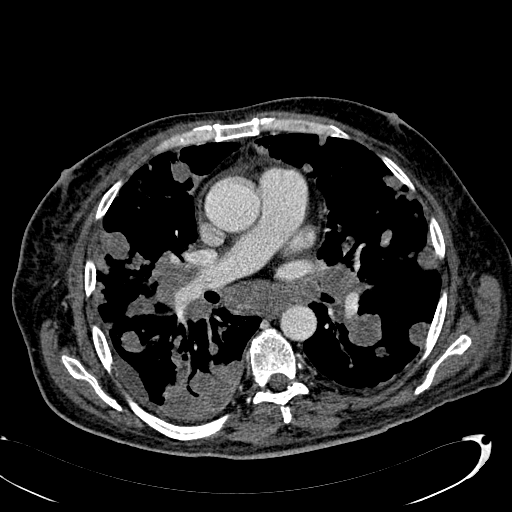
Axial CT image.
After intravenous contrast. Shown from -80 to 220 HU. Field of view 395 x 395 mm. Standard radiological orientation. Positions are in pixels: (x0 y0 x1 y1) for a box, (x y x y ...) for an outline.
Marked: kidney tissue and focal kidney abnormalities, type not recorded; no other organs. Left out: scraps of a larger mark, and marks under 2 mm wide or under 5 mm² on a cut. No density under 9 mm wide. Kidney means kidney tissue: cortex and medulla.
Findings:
This slice is about 12 cm above the level of the kidneys and shows no kidney.